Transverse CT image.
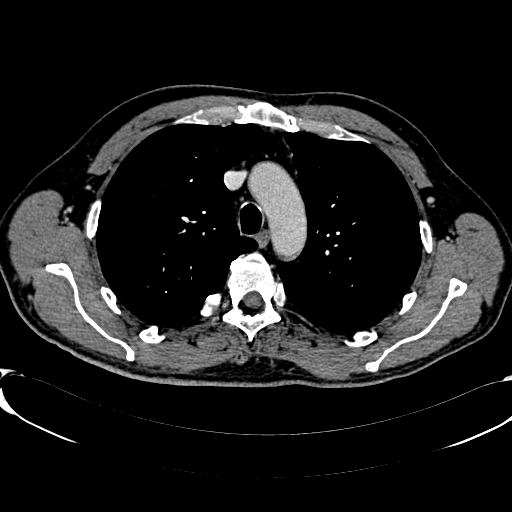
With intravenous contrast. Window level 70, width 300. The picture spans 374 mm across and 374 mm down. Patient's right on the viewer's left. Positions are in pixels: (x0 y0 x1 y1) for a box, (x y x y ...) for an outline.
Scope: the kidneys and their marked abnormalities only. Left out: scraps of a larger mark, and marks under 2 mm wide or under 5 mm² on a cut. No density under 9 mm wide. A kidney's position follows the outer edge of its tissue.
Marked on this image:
No kidney is on this slice, which lies about 18 cm above the level of the kidneys.